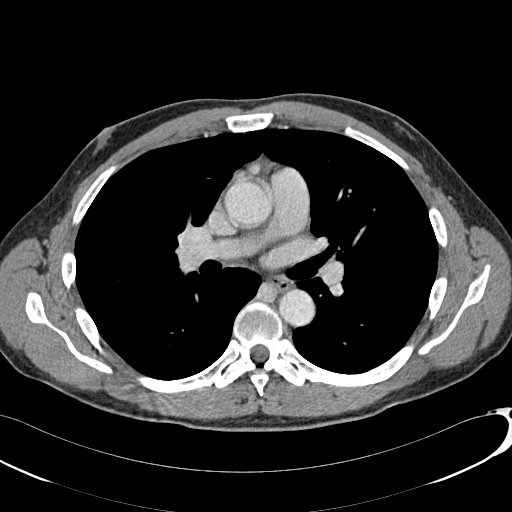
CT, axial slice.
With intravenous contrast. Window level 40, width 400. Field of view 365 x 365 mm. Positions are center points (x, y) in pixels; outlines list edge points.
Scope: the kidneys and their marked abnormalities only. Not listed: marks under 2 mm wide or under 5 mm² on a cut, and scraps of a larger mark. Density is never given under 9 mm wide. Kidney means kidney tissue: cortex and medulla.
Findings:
The slice lies above the level of the kidneys, by about 15 cm; no kidney tissue is cut.